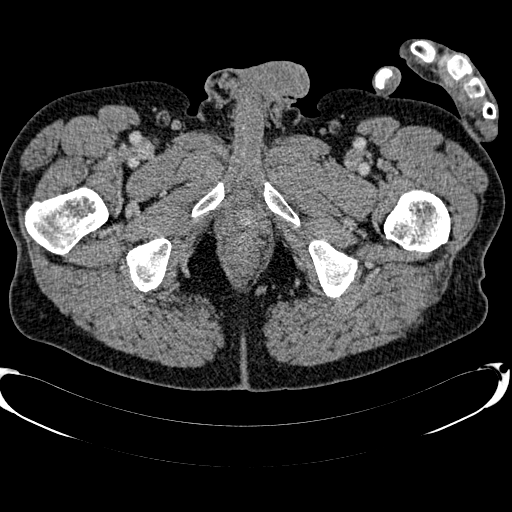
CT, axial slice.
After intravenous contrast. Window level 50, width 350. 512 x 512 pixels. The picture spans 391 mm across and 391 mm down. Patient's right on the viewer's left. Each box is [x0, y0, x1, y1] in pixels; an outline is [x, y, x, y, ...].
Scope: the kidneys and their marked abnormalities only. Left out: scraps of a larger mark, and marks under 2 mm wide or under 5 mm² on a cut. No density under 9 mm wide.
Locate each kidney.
No kidney is on this slice, which lies roughly 22 cm below the level of the kidneys.
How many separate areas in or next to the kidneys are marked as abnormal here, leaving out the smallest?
None.